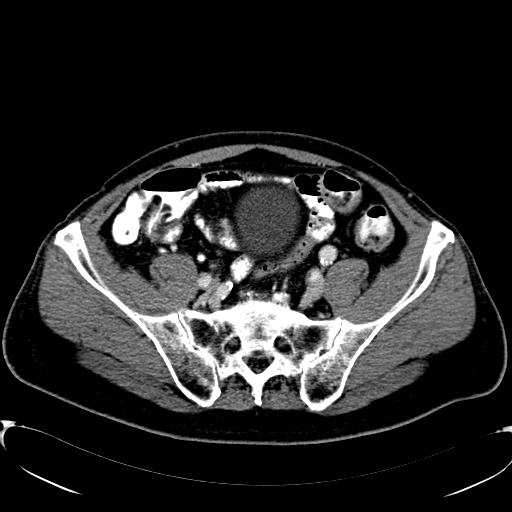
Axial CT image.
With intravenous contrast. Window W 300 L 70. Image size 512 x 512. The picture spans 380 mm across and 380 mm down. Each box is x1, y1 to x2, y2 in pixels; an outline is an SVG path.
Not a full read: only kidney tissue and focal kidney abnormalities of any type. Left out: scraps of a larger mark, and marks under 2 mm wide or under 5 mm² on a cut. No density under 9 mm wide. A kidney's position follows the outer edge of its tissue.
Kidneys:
The slice lies below the level of the kidney, by about 9 cm; no kidney tissue is cut.